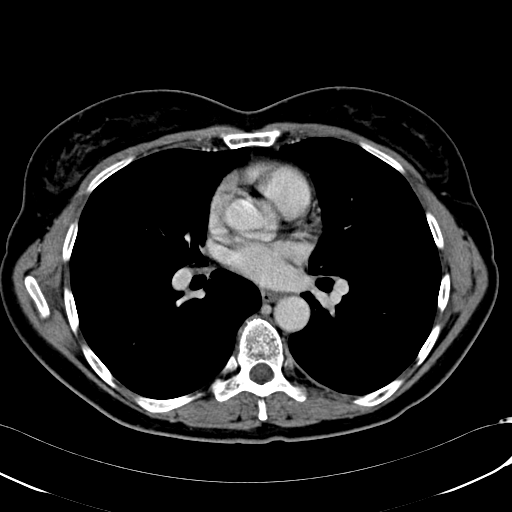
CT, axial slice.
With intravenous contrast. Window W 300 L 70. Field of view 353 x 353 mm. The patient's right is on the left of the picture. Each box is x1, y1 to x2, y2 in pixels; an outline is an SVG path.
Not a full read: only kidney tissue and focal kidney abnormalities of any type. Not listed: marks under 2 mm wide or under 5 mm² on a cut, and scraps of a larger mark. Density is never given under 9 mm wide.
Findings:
The slice lies above the level of the kidneys, by about 12 cm; no kidney tissue is cut.